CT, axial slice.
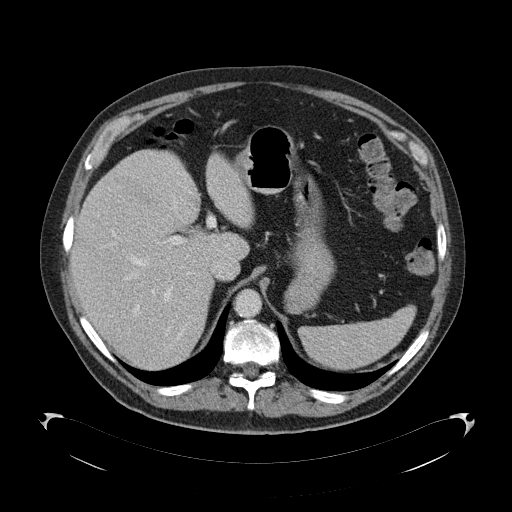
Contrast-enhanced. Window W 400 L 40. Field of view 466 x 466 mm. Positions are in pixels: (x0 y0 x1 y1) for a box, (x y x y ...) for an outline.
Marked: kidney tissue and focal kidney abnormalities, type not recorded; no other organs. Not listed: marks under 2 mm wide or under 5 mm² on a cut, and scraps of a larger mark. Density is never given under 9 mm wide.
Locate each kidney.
This slice is roughly 5 cm above the level of the kidneys and shows no kidney.
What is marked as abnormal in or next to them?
None.